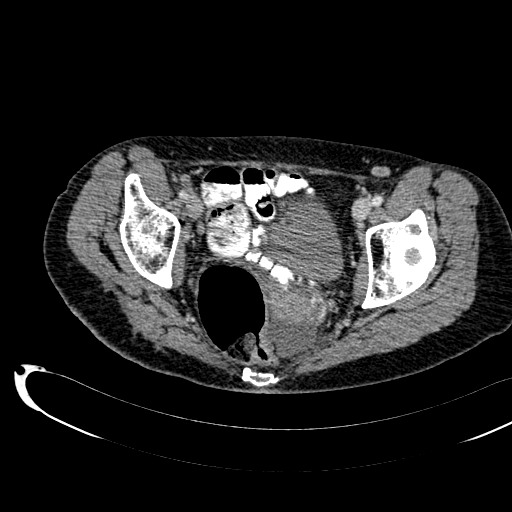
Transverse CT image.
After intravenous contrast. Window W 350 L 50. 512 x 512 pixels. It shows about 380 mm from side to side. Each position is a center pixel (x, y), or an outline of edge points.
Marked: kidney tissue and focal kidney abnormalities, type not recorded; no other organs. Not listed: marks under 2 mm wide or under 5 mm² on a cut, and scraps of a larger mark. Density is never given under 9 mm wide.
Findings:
This slice is about 17 cm below the level of the kidneys and shows no kidney.